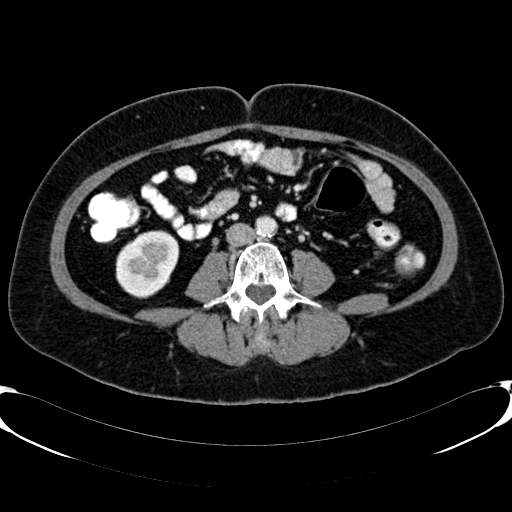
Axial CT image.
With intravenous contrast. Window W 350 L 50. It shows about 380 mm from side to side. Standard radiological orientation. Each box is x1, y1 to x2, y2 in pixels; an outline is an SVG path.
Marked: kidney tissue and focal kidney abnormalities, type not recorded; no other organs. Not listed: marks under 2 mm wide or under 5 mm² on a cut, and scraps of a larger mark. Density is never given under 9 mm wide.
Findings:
Right kidney tissue: x1=114 y1=228 x2=181 y2=300; the slice crosses its lower pole. No left kidney on this image.
No focal abnormality is recorded in the right kidney on this cut.